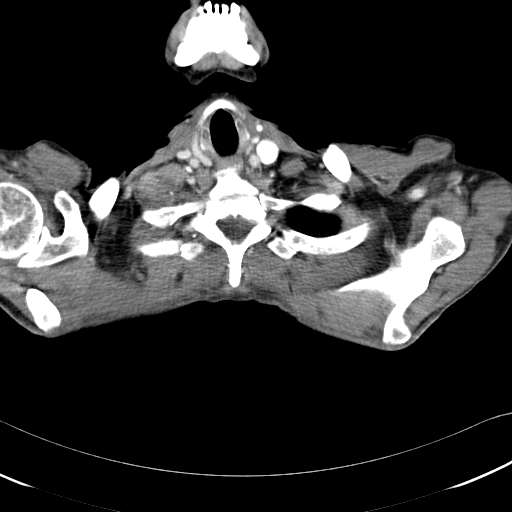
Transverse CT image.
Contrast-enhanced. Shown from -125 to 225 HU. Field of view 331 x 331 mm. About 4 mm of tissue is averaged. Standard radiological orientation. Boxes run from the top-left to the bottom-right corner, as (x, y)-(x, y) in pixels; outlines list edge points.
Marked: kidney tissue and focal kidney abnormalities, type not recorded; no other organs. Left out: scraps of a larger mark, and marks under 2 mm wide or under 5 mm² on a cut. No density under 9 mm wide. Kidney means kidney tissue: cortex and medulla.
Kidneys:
This slice is about 24 cm above the level of the kidneys and shows no kidney.